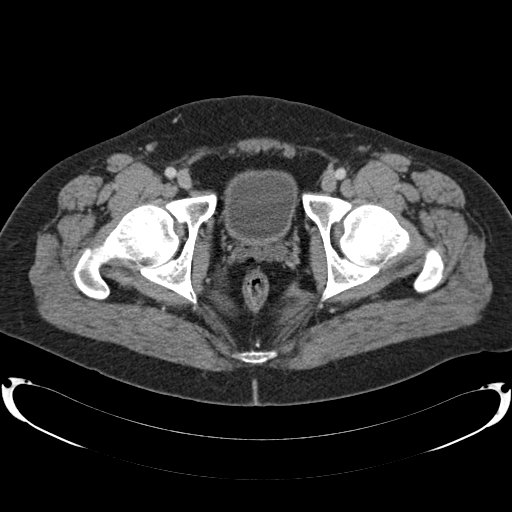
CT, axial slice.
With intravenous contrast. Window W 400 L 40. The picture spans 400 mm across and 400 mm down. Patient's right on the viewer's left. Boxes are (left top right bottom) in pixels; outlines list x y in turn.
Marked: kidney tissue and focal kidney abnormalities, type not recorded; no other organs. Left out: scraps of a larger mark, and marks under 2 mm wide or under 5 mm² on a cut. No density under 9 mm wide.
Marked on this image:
The slice lies below the level of the kidneys, by roughly 19 cm; no kidney tissue is cut.